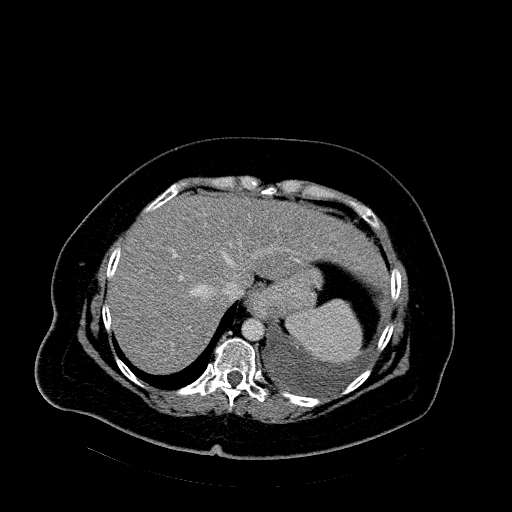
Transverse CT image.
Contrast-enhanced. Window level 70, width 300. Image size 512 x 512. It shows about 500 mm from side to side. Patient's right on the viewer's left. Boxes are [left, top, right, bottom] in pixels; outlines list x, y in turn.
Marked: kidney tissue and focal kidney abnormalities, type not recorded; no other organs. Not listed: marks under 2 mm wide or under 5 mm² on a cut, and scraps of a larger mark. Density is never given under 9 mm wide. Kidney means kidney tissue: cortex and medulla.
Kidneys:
The slice lies above the level of the kidneys, by about 5 cm; no kidney tissue is cut.